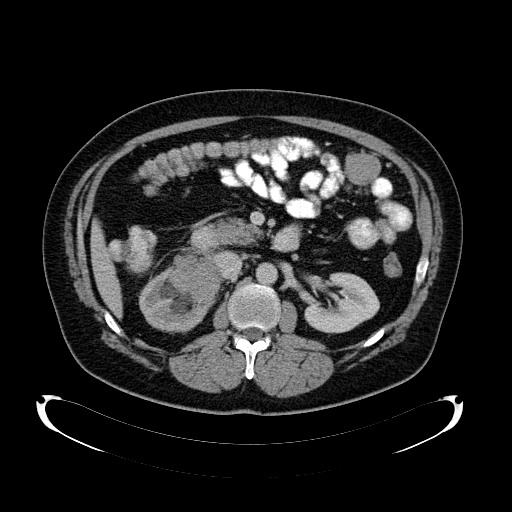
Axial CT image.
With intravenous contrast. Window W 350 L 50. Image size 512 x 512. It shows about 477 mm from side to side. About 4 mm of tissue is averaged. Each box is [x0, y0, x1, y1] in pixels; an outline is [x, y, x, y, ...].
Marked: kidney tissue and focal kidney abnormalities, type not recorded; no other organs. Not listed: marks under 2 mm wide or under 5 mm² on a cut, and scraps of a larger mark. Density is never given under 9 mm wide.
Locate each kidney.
Right kidney tissue: in two parts, outline [175, 259, 177, 260, 175, 268, 179, 273, 180, 281, 178, 282, 180, 288, 173, 283, 168, 282, 165, 284, 161, 291, 162, 295, 164, 297, 170, 298, 172, 300, 172, 309, 176, 313, 182, 315, 195, 306, 197, 306, 199, 304, 192, 294, 195, 294, 199, 299, 204, 302, 213, 302, 213, 305, 206, 310, 203, 318, 195, 326, 183, 331, 168, 331, 156, 328, 147, 320, 144, 313, 141, 311, 139, 305, 140, 295, 147, 283, 152, 278, 166, 269] and outline [191, 257, 199, 259, 211, 259, 220, 269, 220, 276, 214, 274, 217, 271, 216, 271, 212, 270, 208, 266, 201, 266, 198, 263, 191, 260, 190, 259], cut through its interpolar region. Left kidney tissue: [304, 271, 382, 334], at the level of its interpolar region.
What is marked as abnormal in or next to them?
The right kidney has a focal abnormality of 54 x 36 mm, anteromedial part, outline [179, 255, 187, 255, 191, 258, 187, 258, 187, 259, 191, 259, 202, 266, 209, 266, 203, 267, 203, 268, 212, 268, 213, 270, 217, 271, 212, 274, 219, 276, 215, 279, 219, 281, 219, 289, 216, 292, 217, 295, 214, 302, 203, 302, 198, 299, 194, 294, 184, 292, 180, 288, 178, 281, 182, 280, 180, 280, 179, 274, 175, 269, 177, 259, 181, 258, 177, 257]; attenuation near 65 HU, close to the kidney tissue beside it (about 60 HU).
No focal abnormality is marked in the left kidney on this image.